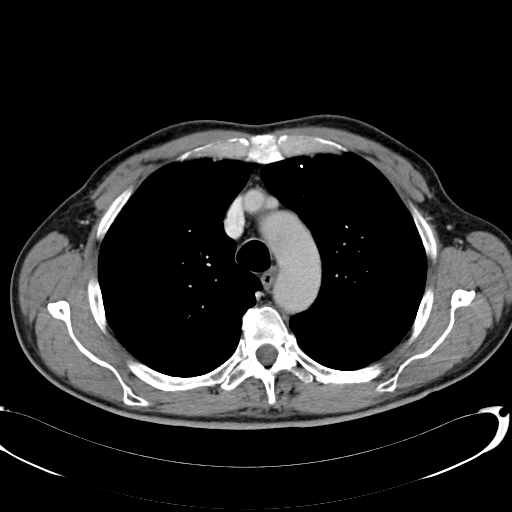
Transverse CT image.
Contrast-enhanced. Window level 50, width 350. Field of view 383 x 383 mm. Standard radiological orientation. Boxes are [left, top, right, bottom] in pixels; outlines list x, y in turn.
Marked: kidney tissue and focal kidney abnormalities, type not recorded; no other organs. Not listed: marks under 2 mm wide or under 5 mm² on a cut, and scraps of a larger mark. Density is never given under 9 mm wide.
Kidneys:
This slice is about 23 cm above the level of the kidneys and shows no kidney.